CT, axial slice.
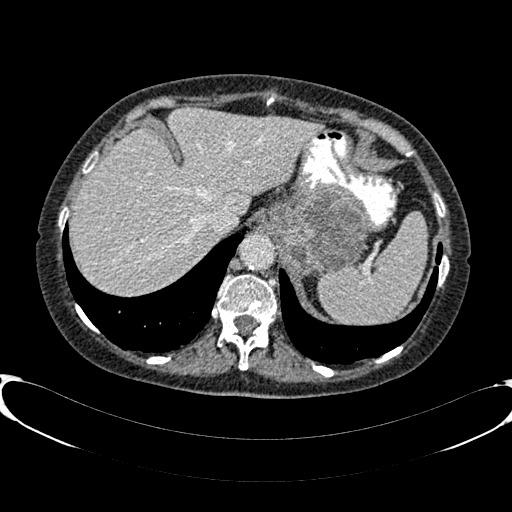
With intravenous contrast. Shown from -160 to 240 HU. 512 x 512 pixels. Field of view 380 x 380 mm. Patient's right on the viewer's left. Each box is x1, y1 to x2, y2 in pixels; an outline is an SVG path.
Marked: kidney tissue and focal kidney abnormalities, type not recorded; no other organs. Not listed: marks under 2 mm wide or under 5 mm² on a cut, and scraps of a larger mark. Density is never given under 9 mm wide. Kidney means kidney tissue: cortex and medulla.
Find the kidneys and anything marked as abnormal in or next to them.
The slice lies above the level of the kidney, by roughly 6 cm; no kidney tissue is cut.